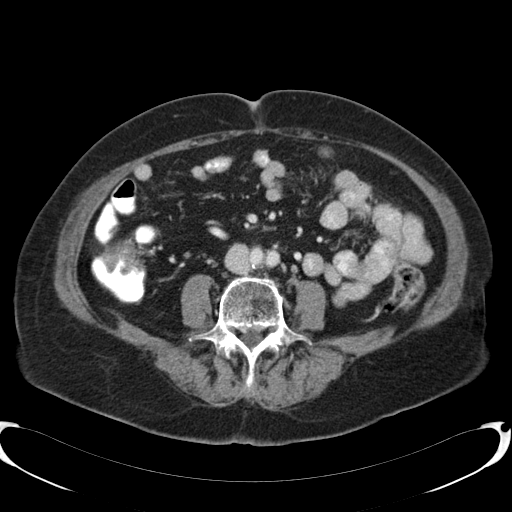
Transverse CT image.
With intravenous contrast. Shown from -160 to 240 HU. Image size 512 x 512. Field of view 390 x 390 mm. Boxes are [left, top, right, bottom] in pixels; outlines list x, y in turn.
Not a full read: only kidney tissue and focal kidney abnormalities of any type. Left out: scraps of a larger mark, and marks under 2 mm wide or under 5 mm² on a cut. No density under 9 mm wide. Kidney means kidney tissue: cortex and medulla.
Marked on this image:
No kidney is on this slice, which lies less than 3 cm below the level of the kidney.